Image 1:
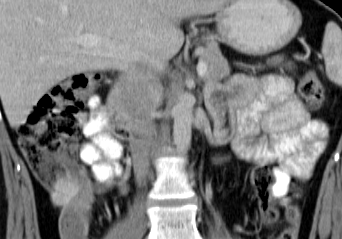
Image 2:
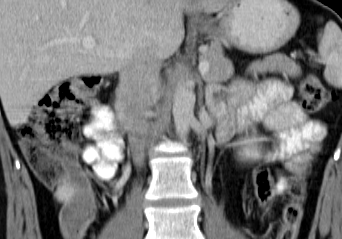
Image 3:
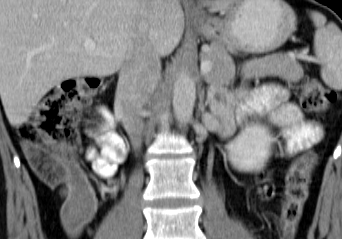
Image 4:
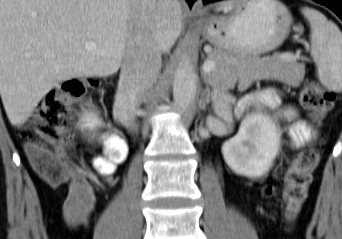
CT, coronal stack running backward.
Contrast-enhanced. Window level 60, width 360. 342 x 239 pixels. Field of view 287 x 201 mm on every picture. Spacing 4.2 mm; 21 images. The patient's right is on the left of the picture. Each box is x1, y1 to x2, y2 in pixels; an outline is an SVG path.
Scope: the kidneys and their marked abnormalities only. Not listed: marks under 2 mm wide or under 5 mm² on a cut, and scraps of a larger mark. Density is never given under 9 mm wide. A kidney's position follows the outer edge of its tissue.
Left kidney: first seen on image 2. The right kidney comes into view on image 4. Image 3: left kidney x1=224 y1=121 x2=275 y2=175. Images 1 to 4: no abnormality recorded.
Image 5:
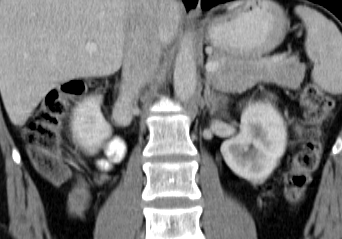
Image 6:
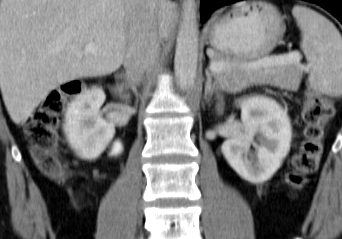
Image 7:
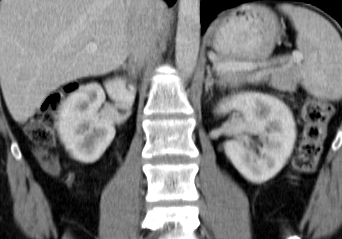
On image 5, right kidney x1=70 y1=93 x2=111 y2=156 and left kidney x1=220 y1=101 x2=288 y2=186. No abnormality is marked on images 5 to 7.
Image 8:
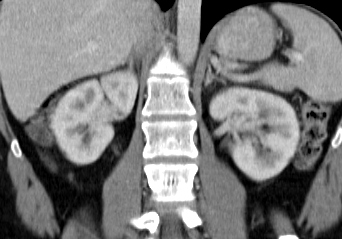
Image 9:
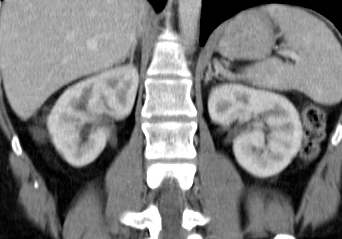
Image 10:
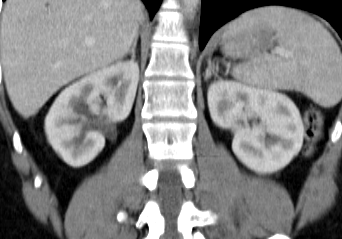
On image 8, right kidney x1=49 y1=71 x2=140 y2=168 and left kidney x1=208 y1=86 x2=302 y2=183. Images 8 to 10: no abnormality recorded.
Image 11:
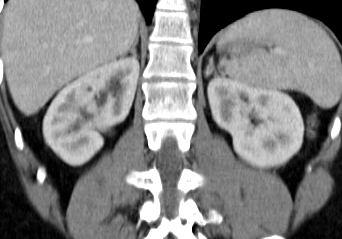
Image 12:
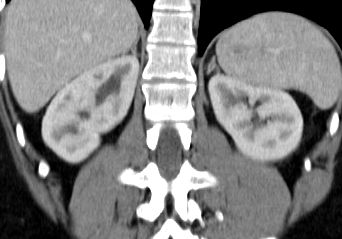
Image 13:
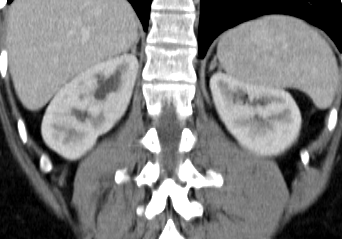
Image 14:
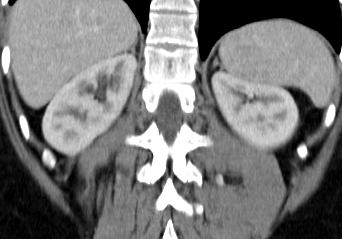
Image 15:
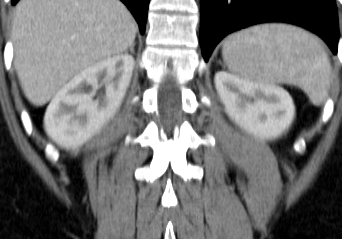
On image 15, right kidney x1=42 y1=53 x2=135 y2=155 and left kidney x1=212 y1=69 x2=297 y2=145. No abnormality is marked on images 11 to 15.
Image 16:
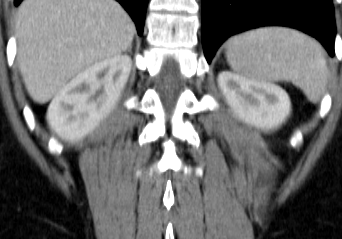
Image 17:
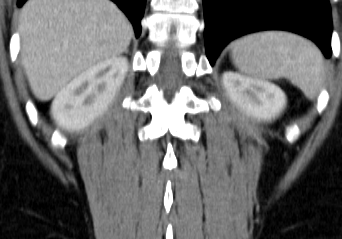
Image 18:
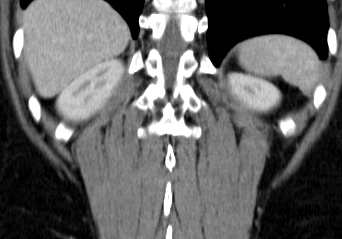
On image 17, right kidney x1=50 y1=55 x2=130 y2=136 and left kidney x1=221 y1=69 x2=288 y2=125. Images 16 to 18: no abnormality recorded.
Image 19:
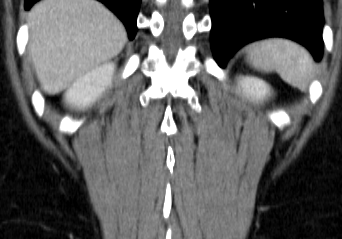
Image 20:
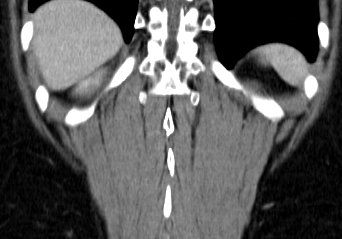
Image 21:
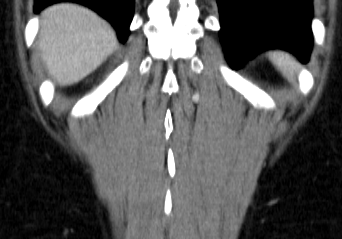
Image 19: right kidney x1=63 y1=63 x2=118 y2=113 and left kidney x1=234 y1=74 x2=274 y2=105. Images 19 to 21: no abnormality recorded. Left kidney: last seen on image 19. Right kidney: last seen on image 20.
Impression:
The right kidney measures about 11 cm from pole to pole (tissue volume about 190 mL), with no marked abnormalities.
The left kidney measures about 11 cm from pole to pole (tissue volume about 190 mL), with no marked abnormalities.